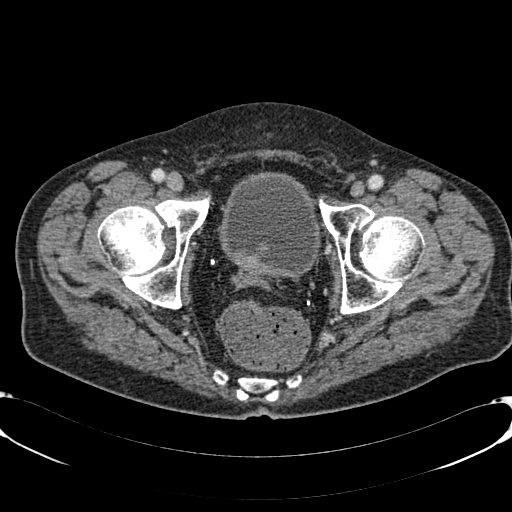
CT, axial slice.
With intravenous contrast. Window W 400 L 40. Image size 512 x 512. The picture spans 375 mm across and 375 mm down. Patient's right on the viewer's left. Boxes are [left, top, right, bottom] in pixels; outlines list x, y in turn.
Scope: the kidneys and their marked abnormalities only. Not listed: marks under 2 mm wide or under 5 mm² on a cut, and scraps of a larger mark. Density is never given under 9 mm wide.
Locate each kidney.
This slice is about 17 cm below the level of the kidneys and shows no kidney.
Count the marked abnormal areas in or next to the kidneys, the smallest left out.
None.